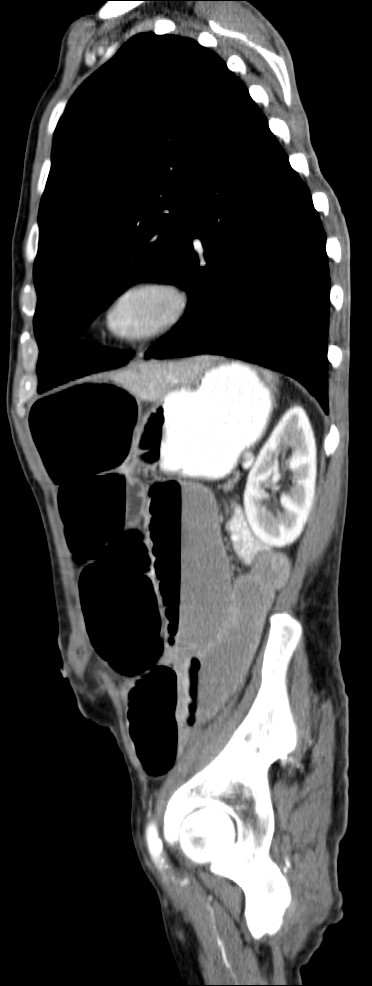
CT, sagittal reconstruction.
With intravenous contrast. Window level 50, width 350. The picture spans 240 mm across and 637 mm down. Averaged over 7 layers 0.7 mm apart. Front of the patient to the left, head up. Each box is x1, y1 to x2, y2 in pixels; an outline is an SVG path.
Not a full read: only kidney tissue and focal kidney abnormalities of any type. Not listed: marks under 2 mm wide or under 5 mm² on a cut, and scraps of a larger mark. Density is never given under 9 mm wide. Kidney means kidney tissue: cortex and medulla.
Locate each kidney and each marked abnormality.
Left kidney x1=242 y1=404 x2=319 y2=550.
No focal abnormality is marked in the left kidney on this image.